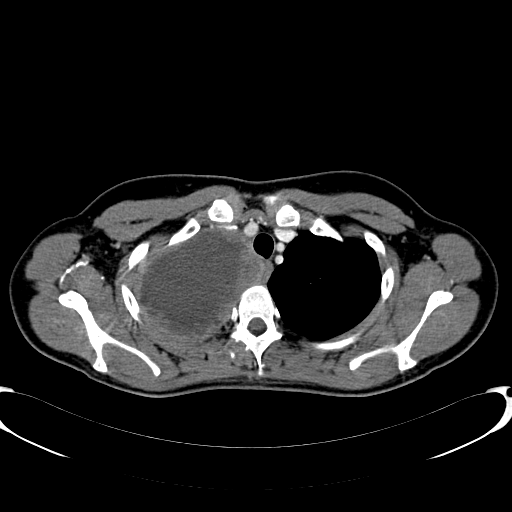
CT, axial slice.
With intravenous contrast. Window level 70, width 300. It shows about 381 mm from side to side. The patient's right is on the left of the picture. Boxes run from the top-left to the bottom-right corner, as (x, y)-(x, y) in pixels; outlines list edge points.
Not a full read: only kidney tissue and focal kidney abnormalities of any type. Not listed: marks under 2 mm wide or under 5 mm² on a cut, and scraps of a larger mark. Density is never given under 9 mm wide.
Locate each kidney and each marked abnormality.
This slice is about 22 cm above the level of the kidneys and shows no kidney.